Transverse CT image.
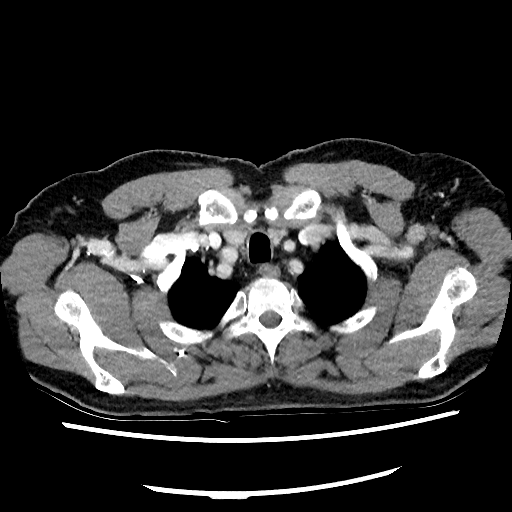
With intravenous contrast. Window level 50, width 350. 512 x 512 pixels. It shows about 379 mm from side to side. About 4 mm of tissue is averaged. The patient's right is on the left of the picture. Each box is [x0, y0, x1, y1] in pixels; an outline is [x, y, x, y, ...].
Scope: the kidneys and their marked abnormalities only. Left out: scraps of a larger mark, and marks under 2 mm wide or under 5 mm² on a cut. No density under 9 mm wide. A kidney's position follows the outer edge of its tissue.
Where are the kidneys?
No kidney is on this slice, which lies roughly 26 cm above the level of the kidneys.
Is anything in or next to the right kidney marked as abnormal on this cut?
No.
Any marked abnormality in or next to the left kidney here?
No.